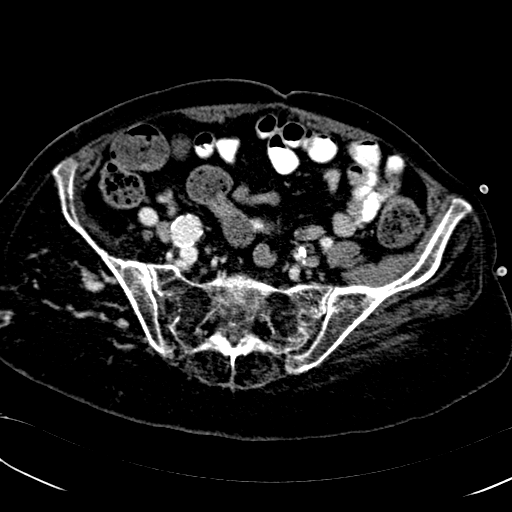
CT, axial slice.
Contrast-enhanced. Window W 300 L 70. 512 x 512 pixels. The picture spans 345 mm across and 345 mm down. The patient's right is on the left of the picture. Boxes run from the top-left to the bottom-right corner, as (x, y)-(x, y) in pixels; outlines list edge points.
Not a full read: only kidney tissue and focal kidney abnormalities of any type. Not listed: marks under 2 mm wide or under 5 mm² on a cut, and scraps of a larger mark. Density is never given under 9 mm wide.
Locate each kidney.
The slice lies below the level of the kidney, by roughly 10 cm; no kidney tissue is cut.
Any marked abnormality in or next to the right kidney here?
No.
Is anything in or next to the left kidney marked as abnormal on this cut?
No.